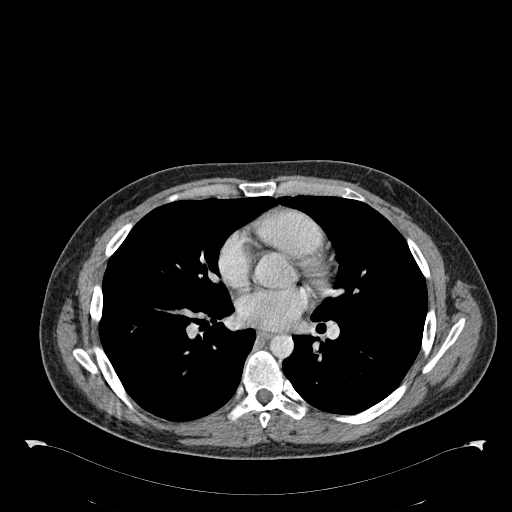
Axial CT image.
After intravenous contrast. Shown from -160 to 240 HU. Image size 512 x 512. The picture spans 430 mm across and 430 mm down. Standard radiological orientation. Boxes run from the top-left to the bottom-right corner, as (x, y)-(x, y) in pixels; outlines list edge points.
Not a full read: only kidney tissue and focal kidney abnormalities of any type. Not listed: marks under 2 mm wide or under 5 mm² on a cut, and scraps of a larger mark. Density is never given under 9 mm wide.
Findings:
No kidney is on this slice, which lies about 13 cm above the level of the kidneys.